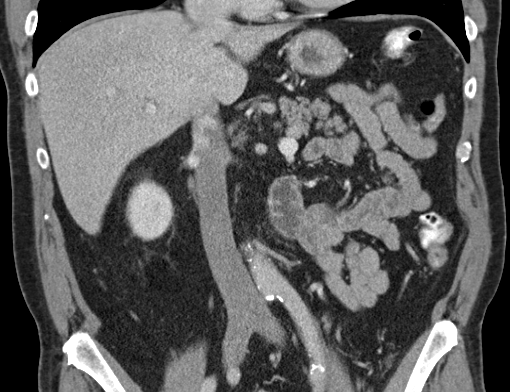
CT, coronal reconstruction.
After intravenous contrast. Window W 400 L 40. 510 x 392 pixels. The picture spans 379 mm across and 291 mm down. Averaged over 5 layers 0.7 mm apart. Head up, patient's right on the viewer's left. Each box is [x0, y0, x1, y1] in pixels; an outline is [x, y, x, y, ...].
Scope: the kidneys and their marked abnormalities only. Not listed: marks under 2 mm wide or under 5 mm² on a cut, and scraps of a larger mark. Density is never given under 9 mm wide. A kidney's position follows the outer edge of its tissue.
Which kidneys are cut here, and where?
The right renal parenchyma is at [127, 180, 174, 242]. No left kidney on this image.
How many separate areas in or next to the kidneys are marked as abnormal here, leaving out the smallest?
None.
No focal lesion is recorded in the right kidney on this cut.